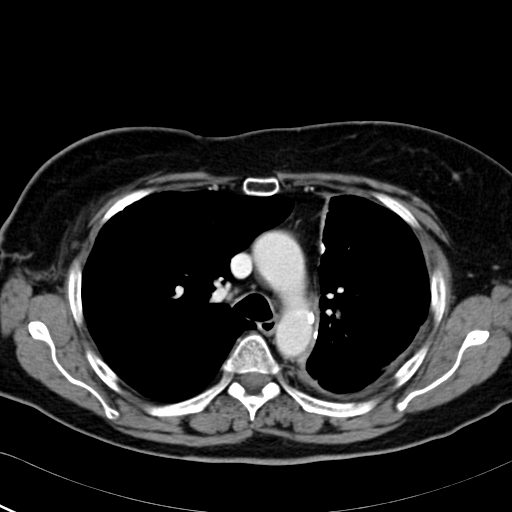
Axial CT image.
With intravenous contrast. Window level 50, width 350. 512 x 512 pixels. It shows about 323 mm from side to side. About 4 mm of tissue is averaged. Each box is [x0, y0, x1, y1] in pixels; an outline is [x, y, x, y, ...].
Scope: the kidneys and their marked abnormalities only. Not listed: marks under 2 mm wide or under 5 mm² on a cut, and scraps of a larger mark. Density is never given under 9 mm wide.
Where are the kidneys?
The slice lies above the level of the kidneys, by roughly 18 cm; no kidney tissue is cut.
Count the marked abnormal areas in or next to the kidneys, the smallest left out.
None.